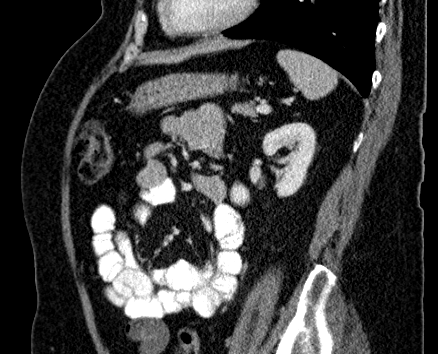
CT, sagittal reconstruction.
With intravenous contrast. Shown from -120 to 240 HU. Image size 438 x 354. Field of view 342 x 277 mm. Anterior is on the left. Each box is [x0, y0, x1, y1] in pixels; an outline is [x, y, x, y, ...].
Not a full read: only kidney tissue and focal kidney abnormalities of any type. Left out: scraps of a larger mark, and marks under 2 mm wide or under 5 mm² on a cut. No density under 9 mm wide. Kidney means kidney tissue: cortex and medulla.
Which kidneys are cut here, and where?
Left kidney tissue: in two parts, outline [235, 184, 241, 184, 246, 188, 249, 193, 249, 200, 247, 203, 236, 204, 231, 199, 232, 188] and outline [298, 122, 303, 122, 313, 129, 315, 133, 315, 151, 313, 158, 307, 169, 305, 179, 301, 186, 292, 195, 281, 198, 278, 196, 277, 185, 282, 179, 283, 170, 294, 149, 287, 145, 281, 148, 276, 154, 271, 156, 265, 154, 263, 150, 263, 142, 265, 137, 270, 132, 278, 128, 286, 127, 290, 124].
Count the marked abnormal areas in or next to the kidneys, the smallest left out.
None.
No focal abnormality is marked in the left kidney on this image.